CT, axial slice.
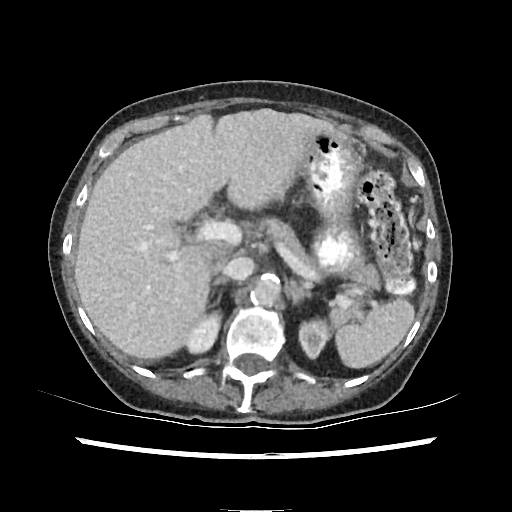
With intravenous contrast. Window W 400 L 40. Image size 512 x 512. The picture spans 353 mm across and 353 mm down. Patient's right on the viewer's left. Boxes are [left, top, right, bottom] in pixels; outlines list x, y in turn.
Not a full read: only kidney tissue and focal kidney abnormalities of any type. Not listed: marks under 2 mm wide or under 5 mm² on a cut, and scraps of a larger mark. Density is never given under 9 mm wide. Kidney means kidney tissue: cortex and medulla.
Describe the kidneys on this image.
Right kidney tissue: outline [215, 314, 219, 315, 220, 317, 220, 332, 215, 339, 215, 342, 212, 347, 204, 351, 193, 353, 190, 352, 187, 348, 187, 343, 189, 336, 194, 327, 205, 318]; the slice crosses its upper third. Left kidney tissue: outline [310, 321, 325, 321, 328, 324, 331, 331, 329, 339, 321, 347, 319, 352, 314, 358, 311, 358, 305, 351, 305, 349, 303, 347, 303, 343, 301, 340, 301, 333, 300, 332, 301, 326], at the level of its upper third.
No abnormality is recorded in either kidney on this cut.